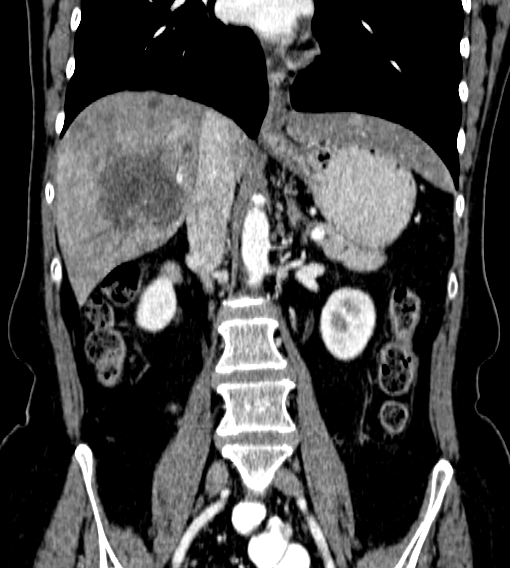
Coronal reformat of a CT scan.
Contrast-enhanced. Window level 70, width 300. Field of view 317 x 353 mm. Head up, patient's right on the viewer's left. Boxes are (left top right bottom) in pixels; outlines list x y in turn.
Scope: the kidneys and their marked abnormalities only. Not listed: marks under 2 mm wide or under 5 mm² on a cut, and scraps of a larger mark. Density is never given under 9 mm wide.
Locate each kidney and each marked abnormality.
The right renal parenchyma is at (134 276 179 333). The left renal parenchyma is at (319 288 378 364).
No focal abnormality is marked in either kidney on this image.